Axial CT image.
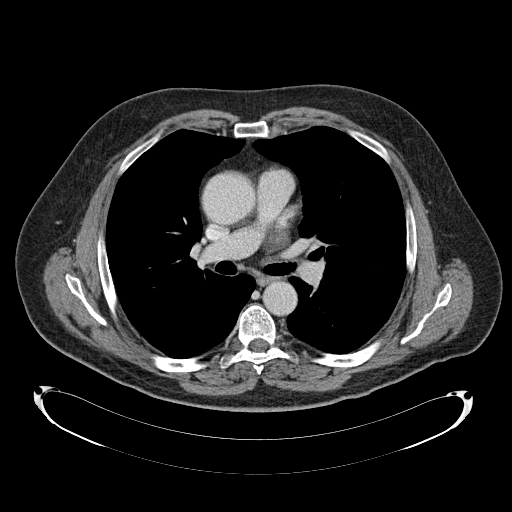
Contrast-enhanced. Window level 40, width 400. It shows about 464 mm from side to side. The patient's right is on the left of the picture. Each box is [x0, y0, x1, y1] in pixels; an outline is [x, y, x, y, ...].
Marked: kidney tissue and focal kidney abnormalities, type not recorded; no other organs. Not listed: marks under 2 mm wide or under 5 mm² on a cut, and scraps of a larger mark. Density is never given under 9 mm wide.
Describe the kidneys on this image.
The slice lies above the level of the kidneys, by roughly 16 cm; no kidney tissue is cut.